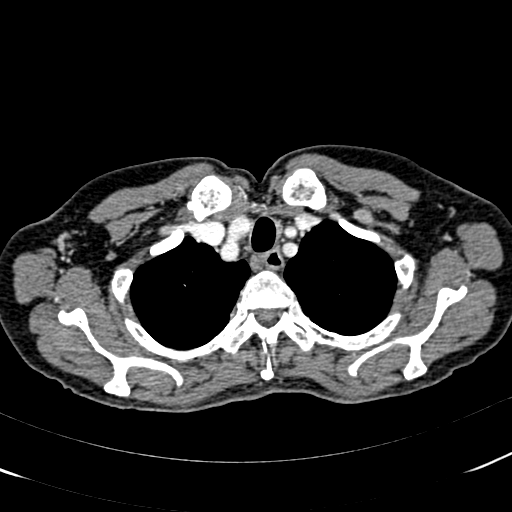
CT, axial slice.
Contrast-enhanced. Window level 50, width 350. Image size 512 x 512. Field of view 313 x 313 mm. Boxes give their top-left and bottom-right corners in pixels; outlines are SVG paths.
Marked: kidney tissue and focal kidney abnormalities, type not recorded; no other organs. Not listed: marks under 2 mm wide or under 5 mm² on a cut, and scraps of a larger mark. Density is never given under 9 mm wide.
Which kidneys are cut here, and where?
The slice lies above the level of the kidneys, by roughly 20 cm; no kidney tissue is cut.
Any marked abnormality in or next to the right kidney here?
No.
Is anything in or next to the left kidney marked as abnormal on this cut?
No.